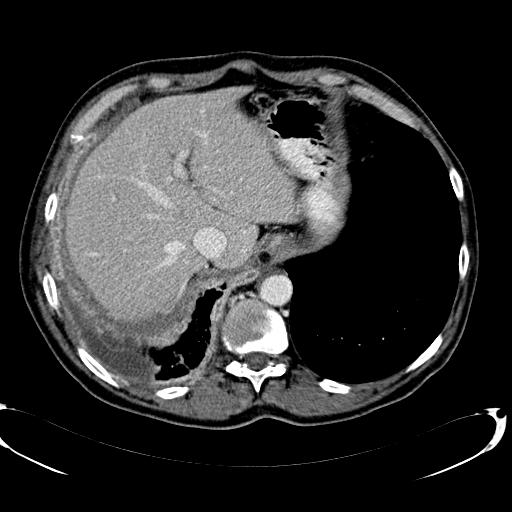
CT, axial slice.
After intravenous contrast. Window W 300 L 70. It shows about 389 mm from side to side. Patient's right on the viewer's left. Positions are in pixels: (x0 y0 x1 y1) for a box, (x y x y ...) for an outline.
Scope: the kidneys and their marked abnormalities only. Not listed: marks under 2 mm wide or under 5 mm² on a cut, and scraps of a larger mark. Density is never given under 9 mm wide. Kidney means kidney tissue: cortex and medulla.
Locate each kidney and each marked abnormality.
This slice is about 3 cm above the level of the kidney and shows no kidney.